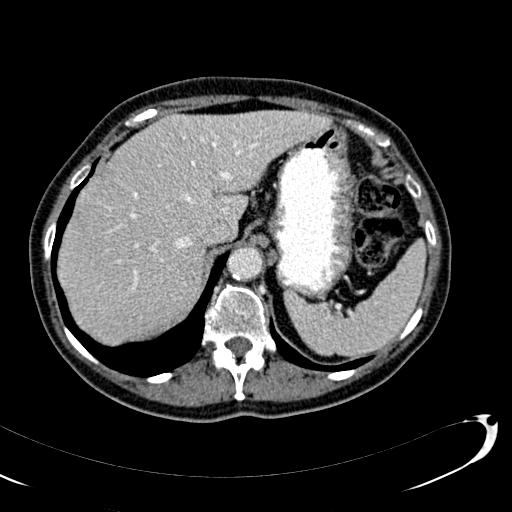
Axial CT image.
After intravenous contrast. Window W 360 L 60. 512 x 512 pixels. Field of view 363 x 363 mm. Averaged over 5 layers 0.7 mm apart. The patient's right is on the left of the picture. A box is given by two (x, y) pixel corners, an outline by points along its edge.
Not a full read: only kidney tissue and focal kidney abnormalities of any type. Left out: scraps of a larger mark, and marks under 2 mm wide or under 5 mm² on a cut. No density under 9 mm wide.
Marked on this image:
This slice is less than 3 cm above the level of the kidneys and shows no kidney.